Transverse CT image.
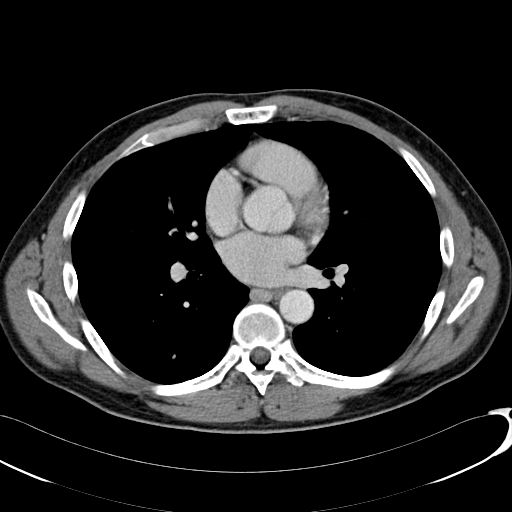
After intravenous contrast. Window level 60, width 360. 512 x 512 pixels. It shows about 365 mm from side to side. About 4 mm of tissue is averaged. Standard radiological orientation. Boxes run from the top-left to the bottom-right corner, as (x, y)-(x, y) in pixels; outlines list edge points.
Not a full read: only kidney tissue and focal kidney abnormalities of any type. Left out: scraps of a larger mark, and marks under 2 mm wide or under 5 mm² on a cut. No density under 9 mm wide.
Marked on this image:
This slice is about 13 cm above the level of the kidneys and shows no kidney.